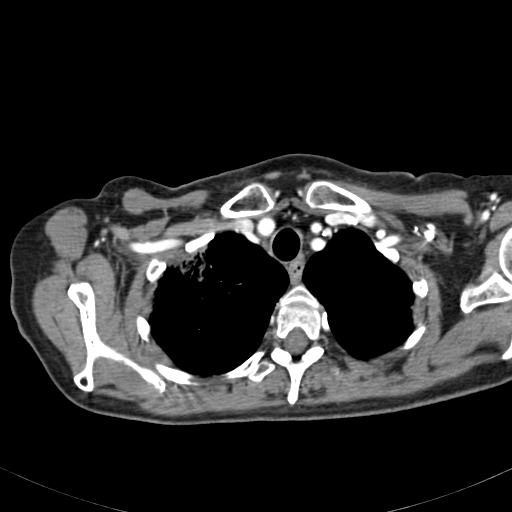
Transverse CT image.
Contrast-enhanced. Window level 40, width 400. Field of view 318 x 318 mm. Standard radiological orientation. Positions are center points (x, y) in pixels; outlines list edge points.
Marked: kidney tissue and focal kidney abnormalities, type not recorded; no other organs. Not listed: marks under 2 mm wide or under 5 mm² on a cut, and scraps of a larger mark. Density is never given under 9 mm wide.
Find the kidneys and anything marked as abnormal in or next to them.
No kidney is on this slice, which lies about 22 cm above the level of the kidneys.